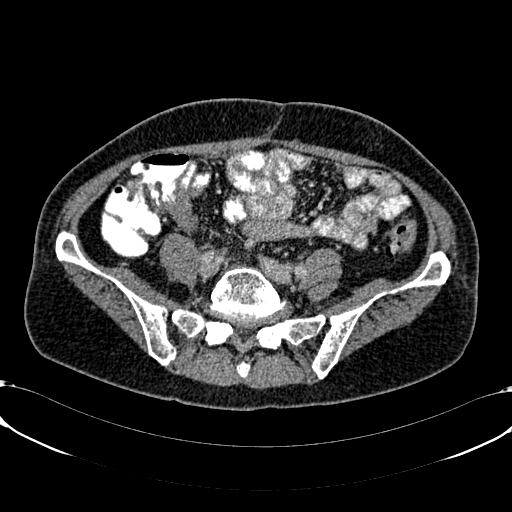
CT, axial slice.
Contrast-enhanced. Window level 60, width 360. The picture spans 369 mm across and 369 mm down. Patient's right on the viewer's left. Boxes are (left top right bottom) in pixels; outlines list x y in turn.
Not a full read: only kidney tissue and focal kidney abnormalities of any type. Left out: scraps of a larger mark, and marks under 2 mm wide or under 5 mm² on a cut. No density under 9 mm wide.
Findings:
This slice is roughly 6 cm below the level of the kidneys and shows no kidney.